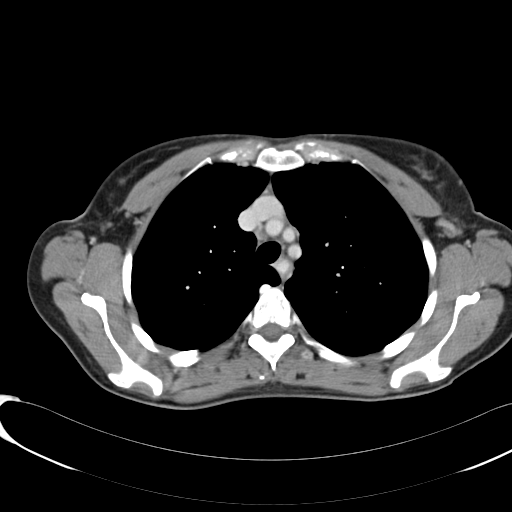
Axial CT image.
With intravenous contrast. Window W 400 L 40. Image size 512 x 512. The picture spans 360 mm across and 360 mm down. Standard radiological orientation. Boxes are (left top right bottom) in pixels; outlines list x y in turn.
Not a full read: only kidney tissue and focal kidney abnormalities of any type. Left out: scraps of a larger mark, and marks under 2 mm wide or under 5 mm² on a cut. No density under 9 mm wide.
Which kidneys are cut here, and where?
No kidney is on this slice, which lies roughly 19 cm above the level of the kidneys.
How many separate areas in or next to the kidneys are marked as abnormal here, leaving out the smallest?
None.